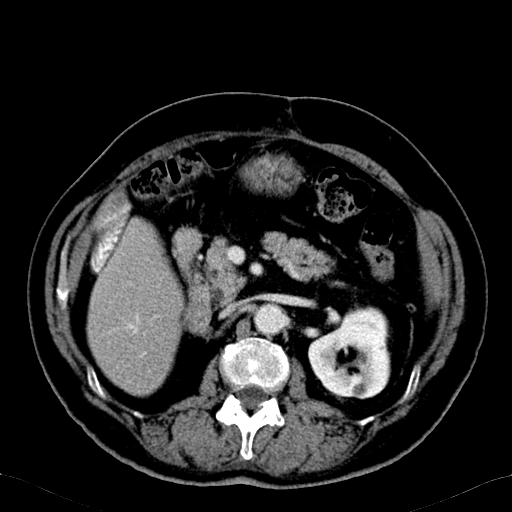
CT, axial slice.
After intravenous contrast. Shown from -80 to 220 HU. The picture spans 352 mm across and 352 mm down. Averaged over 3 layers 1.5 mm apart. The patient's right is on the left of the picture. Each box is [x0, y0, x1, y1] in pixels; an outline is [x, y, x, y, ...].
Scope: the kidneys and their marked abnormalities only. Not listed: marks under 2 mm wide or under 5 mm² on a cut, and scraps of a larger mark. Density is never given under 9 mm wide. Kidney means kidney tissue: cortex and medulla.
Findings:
The right renal fossa holds no kidney. Left kidney tissue: outline [361, 307, 377, 308, 385, 316, 388, 328, 385, 334, 385, 346, 382, 346, 380, 348, 385, 348, 390, 356, 389, 378, 387, 383, 381, 389, 383, 391, 380, 391, 375, 396, 367, 399, 361, 399, 359, 396, 366, 390, 366, 384, 363, 382, 357, 385, 354, 388, 354, 397, 344, 397, 330, 391, 323, 384, 315, 372, 313, 372, 308, 357, 308, 350, 313, 343, 339, 329, 343, 324, 343, 319, 345, 315, 354, 309].
Focal lesion of the left kidney, posterior part, 11 x 8 mm, at [352, 381, 367, 397]. Focal lesion of the left kidney, at [379, 345, 385, 350]; smaller than 5 mm in this plane.